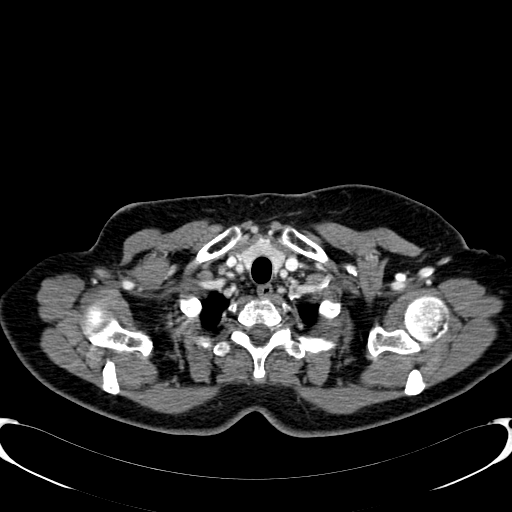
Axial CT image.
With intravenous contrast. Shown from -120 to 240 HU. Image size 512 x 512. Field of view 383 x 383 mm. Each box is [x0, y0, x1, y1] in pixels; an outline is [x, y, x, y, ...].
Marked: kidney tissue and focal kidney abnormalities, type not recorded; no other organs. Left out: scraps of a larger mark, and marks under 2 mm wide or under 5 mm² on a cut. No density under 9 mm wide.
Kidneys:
No kidney is on this slice, which lies roughly 26 cm above the level of the kidneys.